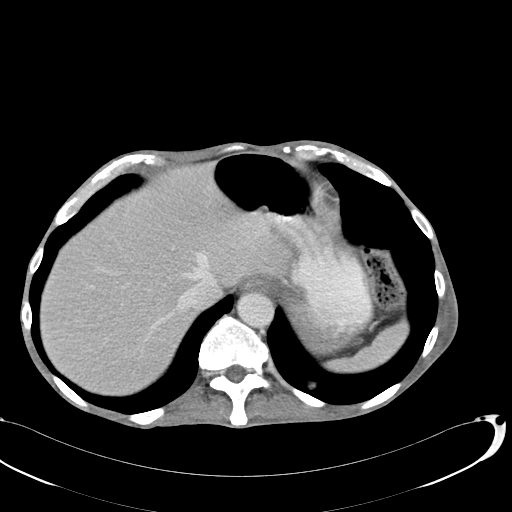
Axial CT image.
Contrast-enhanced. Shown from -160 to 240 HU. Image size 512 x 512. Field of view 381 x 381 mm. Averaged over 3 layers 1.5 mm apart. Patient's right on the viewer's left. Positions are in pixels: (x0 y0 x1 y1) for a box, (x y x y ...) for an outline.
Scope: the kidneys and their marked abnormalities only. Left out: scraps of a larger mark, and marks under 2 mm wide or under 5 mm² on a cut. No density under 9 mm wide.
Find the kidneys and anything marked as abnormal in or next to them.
No kidney is on this slice, which lies about 8 cm above the level of the kidney.